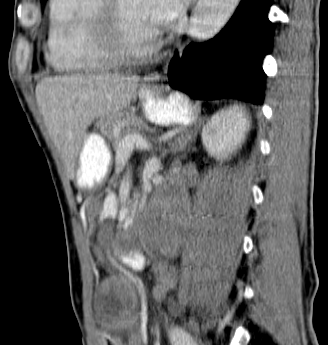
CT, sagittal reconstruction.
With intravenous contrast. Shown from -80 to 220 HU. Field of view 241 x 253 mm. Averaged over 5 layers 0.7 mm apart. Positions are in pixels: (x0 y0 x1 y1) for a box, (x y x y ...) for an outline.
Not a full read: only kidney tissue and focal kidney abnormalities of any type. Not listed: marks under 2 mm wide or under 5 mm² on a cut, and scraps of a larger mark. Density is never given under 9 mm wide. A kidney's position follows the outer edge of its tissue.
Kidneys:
Left kidney (199 104 252 159).
No focal lesion is recorded in the left kidney on this cut.